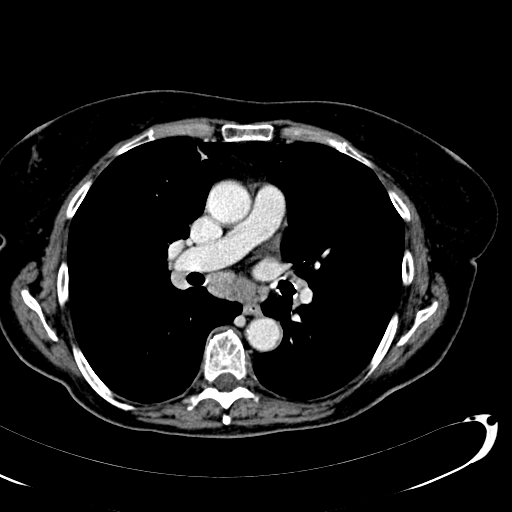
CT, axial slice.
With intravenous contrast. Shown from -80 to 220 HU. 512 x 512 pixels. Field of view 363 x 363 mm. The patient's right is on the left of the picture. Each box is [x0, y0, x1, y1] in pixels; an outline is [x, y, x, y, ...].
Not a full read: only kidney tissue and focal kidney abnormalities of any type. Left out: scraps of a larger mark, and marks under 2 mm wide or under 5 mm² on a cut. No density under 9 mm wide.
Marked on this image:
This slice is about 14 cm above the level of the kidneys and shows no kidney.